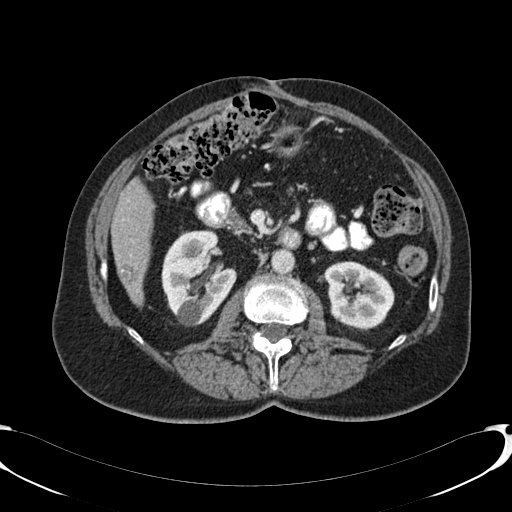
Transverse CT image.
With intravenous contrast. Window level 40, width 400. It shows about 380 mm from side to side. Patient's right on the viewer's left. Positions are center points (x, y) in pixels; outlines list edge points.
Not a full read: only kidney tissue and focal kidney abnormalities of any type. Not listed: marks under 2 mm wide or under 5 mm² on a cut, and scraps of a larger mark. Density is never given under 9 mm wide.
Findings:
Right kidney tissue: outline (191, 232) (213, 232) (217, 239) (216, 247) (202, 258) (201, 268) (199, 272) (190, 281) (188, 291) (192, 295) (203, 295) (205, 293) (206, 284) (216, 271) (221, 272) (227, 269) (233, 269) (236, 273) (236, 279) (229, 291) (229, 294) (210, 316) (199, 325) (196, 324) (199, 321) (203, 313) (200, 302) (197, 299) (194, 298) (185, 301) (178, 310) (177, 316) (174, 312) (172, 312) (172, 309) (168, 306) (168, 299) (162, 285) (162, 269) (163, 272) (164, 264) (170, 249) (180, 238), at the level of its mid portion. Left kidney tissue: outline (345, 261) (353, 261) (364, 265) (369, 269) (372, 269) (373, 271) (383, 276) (392, 288) (394, 303) (391, 309) (385, 316) (384, 321) (379, 325) (372, 327) (371, 329) (360, 329) (359, 327) (345, 325) (344, 323) (340, 322) (342, 319) (340, 316) (335, 319) (334, 316) (331, 314) (329, 284) (327, 283) (325, 278) (326, 269) (331, 265).
The right kidney has a focal abnormality of 21 mm, posterior part, at center (190, 312); about 10 HU inside, close to water in density, lower than the kidney tissue beside it (about 150 HU).
Focal abnormality of the left kidney, at center (339, 319); smaller than 5 mm in this plane.